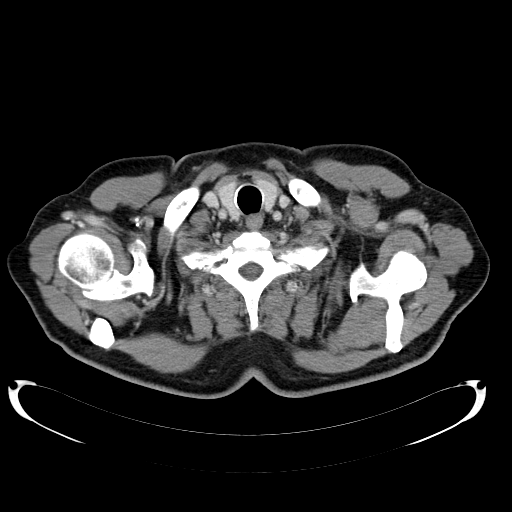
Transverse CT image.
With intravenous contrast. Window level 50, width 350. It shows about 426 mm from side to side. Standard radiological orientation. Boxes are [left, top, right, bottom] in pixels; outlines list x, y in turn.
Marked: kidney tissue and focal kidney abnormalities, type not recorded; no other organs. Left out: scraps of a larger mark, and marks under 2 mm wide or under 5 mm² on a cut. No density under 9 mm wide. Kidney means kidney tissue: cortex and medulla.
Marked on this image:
The slice lies above the level of the kidneys, by about 27 cm; no kidney tissue is cut.